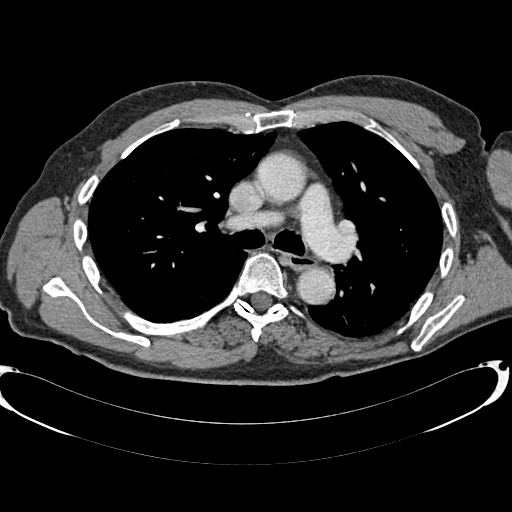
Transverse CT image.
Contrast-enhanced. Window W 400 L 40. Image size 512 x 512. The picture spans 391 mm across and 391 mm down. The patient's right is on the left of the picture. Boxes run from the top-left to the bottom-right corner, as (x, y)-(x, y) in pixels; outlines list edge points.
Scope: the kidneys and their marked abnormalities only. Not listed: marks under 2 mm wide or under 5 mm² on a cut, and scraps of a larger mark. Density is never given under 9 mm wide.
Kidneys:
No kidney is on this slice, which lies about 18 cm above the level of the kidneys.